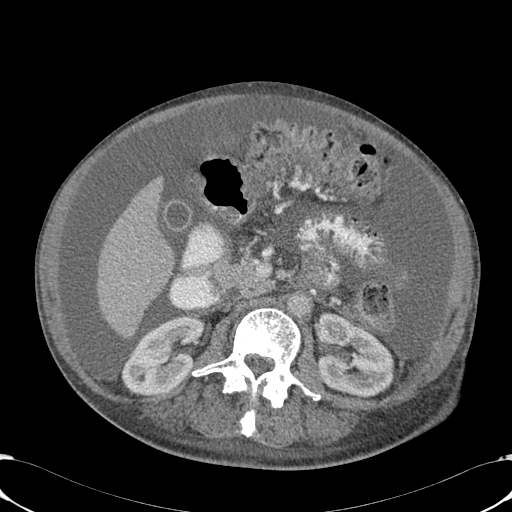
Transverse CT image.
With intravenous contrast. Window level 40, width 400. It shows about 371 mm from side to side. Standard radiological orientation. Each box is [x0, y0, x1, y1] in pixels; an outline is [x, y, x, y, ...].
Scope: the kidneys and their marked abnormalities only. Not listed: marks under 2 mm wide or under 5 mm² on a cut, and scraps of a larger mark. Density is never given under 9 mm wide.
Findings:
Right kidney tissue: outline [182, 317, 199, 319, 203, 323, 203, 333, 201, 334, 200, 338, 193, 344, 184, 345, 181, 344, 180, 341, 178, 342, 171, 350, 167, 362, 163, 365, 164, 366, 166, 366, 168, 363, 172, 362, 174, 357, 179, 353, 184, 353, 185, 355, 189, 355, 192, 357, 192, 370, 189, 372, 188, 377, 185, 379, 185, 381, 179, 386, 179, 391, 169, 393, 168, 395, 159, 396, 135, 395, 134, 393, 131, 393, 130, 390, 126, 388, 126, 385, 124, 384, 122, 372, 128, 359, 130, 358, 131, 353, 137, 347, 139, 341, 146, 334, 154, 330, 155, 328, 159, 327, 161, 324]; the slice crosses its mid portion. Left kidney tissue: outline [323, 314, 336, 314, 347, 319, 356, 327, 376, 337, 390, 352, 393, 357, 393, 377, 387, 390, 377, 395, 352, 395, 336, 391, 322, 382, 319, 377, 319, 359, 321, 356, 334, 356, 340, 358, 343, 362, 353, 364, 354, 359, 357, 358, 355, 357, 358, 352, 357, 350, 350, 343, 334, 344, 321, 341, 319, 318], at the level of its mid portion.
No focal abnormality is marked in either kidney on this image.